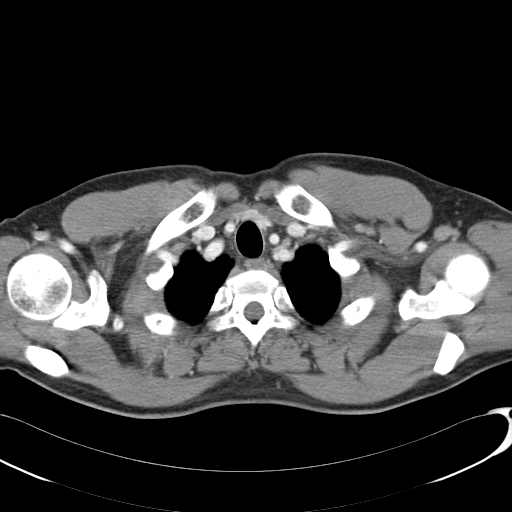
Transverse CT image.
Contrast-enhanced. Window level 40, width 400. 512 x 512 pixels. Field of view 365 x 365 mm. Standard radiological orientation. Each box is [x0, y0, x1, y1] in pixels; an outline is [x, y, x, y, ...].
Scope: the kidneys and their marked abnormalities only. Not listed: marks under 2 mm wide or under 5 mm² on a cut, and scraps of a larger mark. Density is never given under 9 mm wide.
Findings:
This slice is roughly 27 cm above the level of the kidneys and shows no kidney.